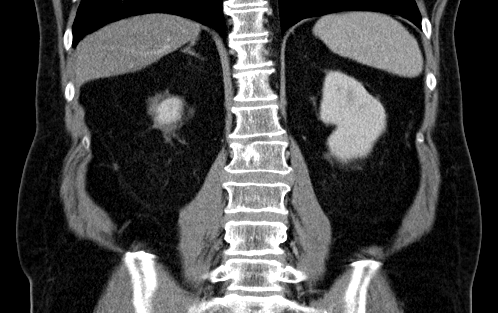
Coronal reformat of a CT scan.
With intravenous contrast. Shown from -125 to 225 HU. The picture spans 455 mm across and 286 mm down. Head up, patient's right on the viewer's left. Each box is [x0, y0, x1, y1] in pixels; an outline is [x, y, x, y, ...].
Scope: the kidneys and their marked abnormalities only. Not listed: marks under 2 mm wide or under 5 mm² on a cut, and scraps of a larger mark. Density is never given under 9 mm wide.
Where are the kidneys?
The right renal parenchyma is at [151, 95, 183, 128]. The left renal parenchyma is at [318, 69, 388, 164].
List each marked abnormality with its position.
No focal abnormality is marked in either kidney on this image.